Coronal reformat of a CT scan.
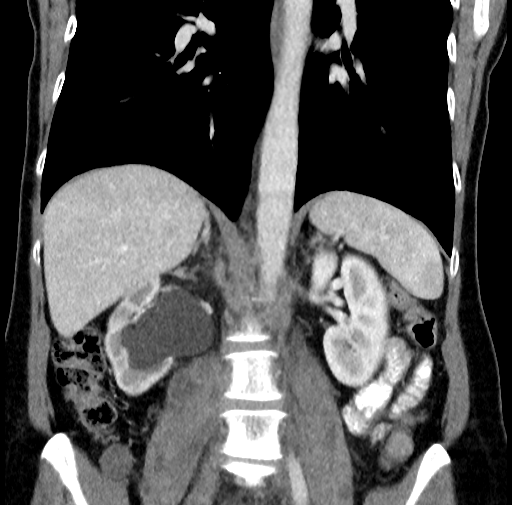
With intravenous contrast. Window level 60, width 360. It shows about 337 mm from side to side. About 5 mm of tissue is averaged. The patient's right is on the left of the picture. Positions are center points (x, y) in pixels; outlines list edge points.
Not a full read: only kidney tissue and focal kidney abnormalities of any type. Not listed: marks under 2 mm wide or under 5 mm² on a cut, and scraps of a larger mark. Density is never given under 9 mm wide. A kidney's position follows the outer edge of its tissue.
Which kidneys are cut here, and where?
Right kidney tissue: outline (149, 276) (153, 276) (160, 280) (160, 289) (156, 294) (152, 304) (147, 305) (145, 307) (146, 312) (135, 320) (134, 318) (126, 327) (123, 333) (123, 343) (128, 348) (129, 361) (133, 368) (147, 370) (159, 364) (167, 357) (172, 357) (173, 363) (167, 374) (145, 393) (140, 395) (130, 395) (119, 386) (117, 379) (115, 377) (114, 368) (107, 351) (106, 339) (108, 333) (108, 326) (110, 317) (118, 305) (135, 289) (143, 279). Left kidney tissue: in two parts, outline (321, 253) (328, 253) (333, 255) (336, 260) (336, 268) (332, 278) (324, 287) (320, 295) (316, 297) (313, 295) (312, 289) (313, 285) (313, 268) (316, 257) and outline (350, 256) (355, 256) (367, 262) (373, 268) (386, 291) (389, 306) (387, 312) (389, 333) (381, 362) (370, 380) (360, 387) (350, 387) (339, 381) (330, 368) (323, 347) (323, 338) (328, 328) (334, 325) (346, 323) (351, 315) (351, 312) (348, 308) (348, 304) (345, 298) (345, 287) (342, 283) (342, 265) (344, 260).
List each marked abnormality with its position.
No focal abnormality is marked in either kidney on this image.